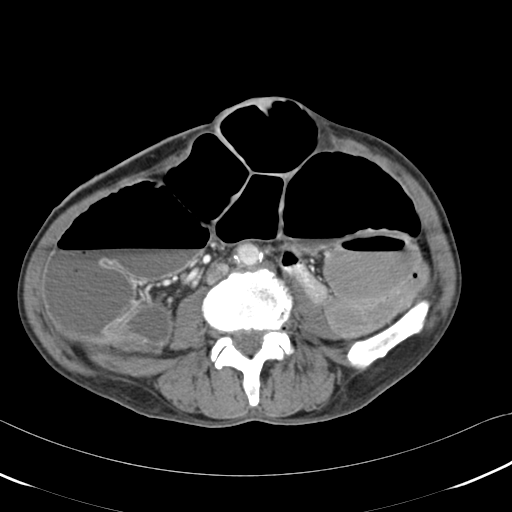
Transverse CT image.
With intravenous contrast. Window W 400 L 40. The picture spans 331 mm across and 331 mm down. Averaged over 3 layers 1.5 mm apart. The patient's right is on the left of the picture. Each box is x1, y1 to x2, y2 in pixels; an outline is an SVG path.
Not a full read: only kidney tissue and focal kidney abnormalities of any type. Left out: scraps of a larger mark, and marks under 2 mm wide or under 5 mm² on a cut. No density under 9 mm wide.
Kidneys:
This slice is about 5 cm below the level of the kidneys and shows no kidney.